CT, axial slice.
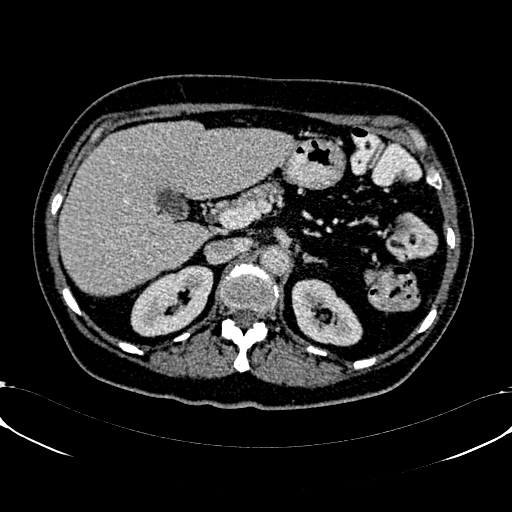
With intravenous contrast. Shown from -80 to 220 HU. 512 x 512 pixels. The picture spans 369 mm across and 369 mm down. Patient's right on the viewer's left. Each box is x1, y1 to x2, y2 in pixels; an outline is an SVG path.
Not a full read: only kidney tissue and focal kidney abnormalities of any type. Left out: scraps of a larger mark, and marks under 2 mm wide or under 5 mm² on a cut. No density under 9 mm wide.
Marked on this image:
Right kidney x1=129 y1=264 x2=215 y2=339, at the level of its upper pole. Left kidney x1=290 y1=278 x2=364 y2=348, at the level of its upper pole.
No lesion is recorded in either kidney on this cut.